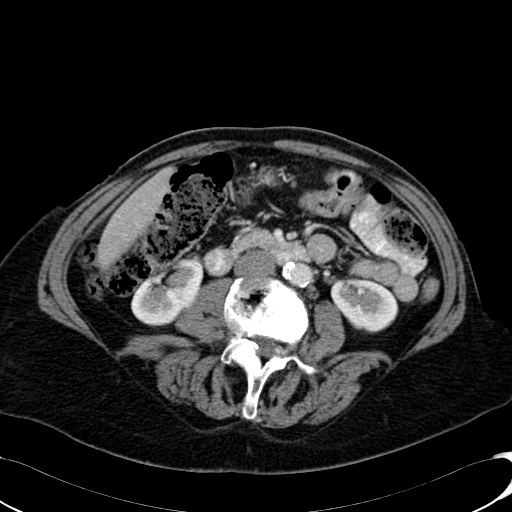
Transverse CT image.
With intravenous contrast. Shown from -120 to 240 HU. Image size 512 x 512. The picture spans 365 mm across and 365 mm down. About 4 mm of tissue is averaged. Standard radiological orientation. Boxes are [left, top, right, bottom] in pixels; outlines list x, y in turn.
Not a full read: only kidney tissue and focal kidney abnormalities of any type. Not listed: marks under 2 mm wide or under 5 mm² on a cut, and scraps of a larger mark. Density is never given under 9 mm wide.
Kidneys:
Right kidney [129, 258, 205, 326], at the level of its lower pole. The left renal parenchyma is at [329, 278, 399, 334], at the level of its lower pole.
No focal abnormality is marked in either kidney on this image.